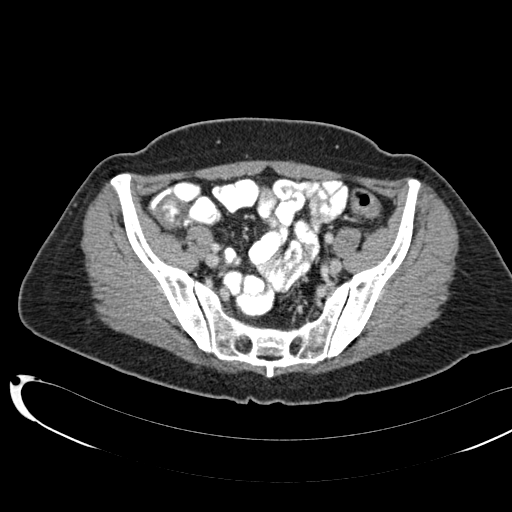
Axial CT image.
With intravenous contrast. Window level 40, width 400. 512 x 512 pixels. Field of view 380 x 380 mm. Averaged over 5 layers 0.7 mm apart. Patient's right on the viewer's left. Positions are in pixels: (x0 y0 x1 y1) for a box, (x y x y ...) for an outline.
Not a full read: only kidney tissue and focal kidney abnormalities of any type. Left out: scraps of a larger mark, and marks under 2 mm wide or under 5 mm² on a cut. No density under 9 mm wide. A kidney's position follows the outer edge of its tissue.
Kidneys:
This slice is roughly 9 cm below the level of the kidneys and shows no kidney.